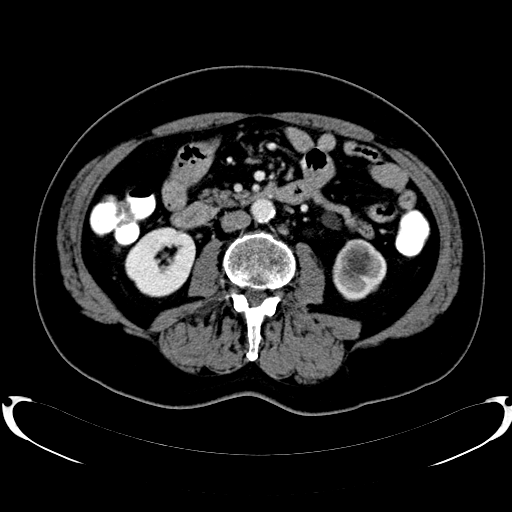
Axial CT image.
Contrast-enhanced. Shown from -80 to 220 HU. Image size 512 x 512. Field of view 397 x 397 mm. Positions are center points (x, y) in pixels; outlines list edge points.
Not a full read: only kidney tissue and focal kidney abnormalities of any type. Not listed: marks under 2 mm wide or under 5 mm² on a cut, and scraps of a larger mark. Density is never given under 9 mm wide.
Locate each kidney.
Right kidney tissue: outline (161, 228) (172, 228) (177, 232) (188, 234) (196, 247) (196, 254) (190, 273) (188, 274) (187, 279) (183, 283) (181, 288) (179, 288) (169, 295) (162, 295) (161, 297) (155, 297) (154, 295) (148, 295) (139, 289) (137, 283) (132, 279) (127, 272) (126, 258) (128, 253) (138, 244) (144, 236) (154, 230) (160, 230). Left kidney tissue: outline (355, 239) (368, 242) (383, 256) (387, 264) (387, 272) (381, 284) (376, 290) (363, 298) (348, 299) (345, 298) (339, 292) (335, 285) (334, 269) (339, 252) (348, 241); the slice crosses its lower third.
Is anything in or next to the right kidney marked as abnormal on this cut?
No. No focal lesion is recorded in the right kidney on this cut.
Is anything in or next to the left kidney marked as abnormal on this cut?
No. No focal abnormality is marked in the left kidney on this image.